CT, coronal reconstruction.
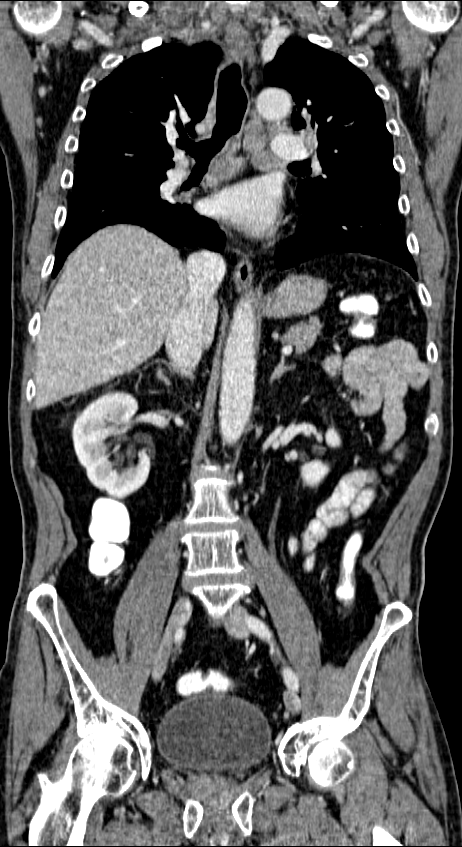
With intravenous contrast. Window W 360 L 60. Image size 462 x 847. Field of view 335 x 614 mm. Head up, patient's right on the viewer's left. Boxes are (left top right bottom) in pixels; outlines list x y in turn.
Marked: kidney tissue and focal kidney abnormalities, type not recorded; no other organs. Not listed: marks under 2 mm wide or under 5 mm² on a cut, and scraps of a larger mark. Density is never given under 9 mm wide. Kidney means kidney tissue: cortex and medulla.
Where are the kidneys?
The right renal parenchyma is at (70 391 152 501). Left kidney tissue: in two parts, outline (313 460 322 460 328 464 329 472 317 488 306 489 303 487 302 482 300 480 300 466 306 462 310 462) and outline (329 426 334 426 336 428 342 439 342 443 340 445 340 447 337 447 335 449 331 449 329 447 327 447 327 445 325 443 326 438 325 433).
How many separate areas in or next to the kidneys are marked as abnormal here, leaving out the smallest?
None.
No focal abnormality is marked in either kidney on this image.